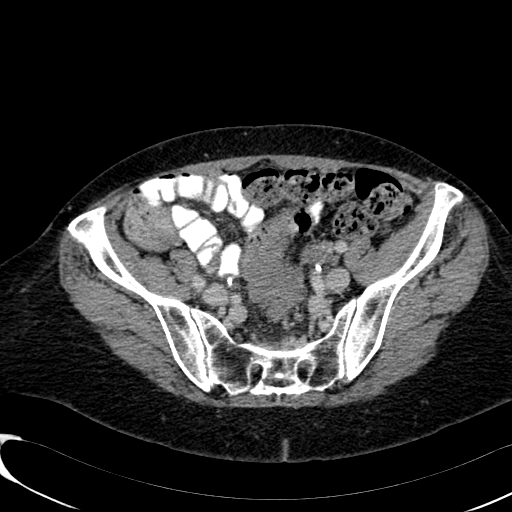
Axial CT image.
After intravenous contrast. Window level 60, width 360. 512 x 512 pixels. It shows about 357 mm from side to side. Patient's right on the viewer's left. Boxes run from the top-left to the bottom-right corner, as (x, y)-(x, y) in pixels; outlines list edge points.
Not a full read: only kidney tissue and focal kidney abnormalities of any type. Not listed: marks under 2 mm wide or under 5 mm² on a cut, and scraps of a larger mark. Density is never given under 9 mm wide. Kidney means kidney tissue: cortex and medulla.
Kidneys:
This slice is roughly 9 cm below the level of the kidneys and shows no kidney.